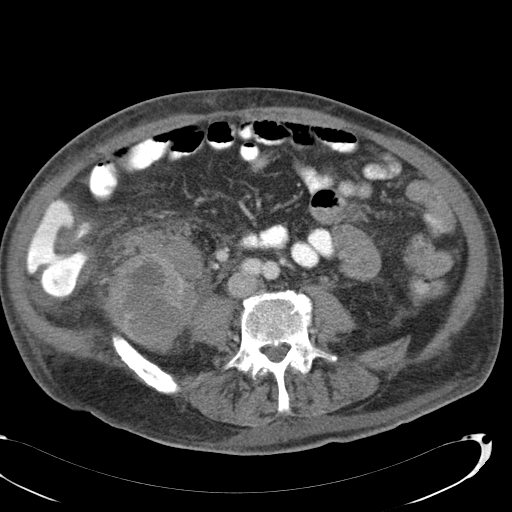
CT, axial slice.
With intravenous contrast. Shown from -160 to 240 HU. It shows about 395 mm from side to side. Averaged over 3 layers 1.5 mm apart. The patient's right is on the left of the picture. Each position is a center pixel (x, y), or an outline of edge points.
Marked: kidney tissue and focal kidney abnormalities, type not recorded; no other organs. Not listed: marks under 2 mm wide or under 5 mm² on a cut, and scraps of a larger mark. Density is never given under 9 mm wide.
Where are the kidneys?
On the right, this cut meets only the focal lesion; it joins the kidney tissue on other slices. No left kidney on this image.
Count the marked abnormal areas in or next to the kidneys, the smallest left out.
One.
- 99 x 86 mm focal lesion of the right kidney, outline (167, 225) (180, 231) (195, 245) (205, 263) (204, 264) (210, 270) (212, 286) (208, 298) (205, 300) (203, 306) (198, 312) (198, 316) (191, 322) (188, 328) (186, 328) (177, 336) (174, 340) (173, 348) (170, 351) (158, 352) (131, 340) (120, 332) (116, 324) (109, 318) (106, 313) (104, 298) (108, 288) (108, 278) (115, 273) (117, 270) (117, 266) (123, 260) (123, 253) (120, 250) (115, 250) (113, 246) (116, 236) (133, 228) (157, 228); attenuation near 40 HU.